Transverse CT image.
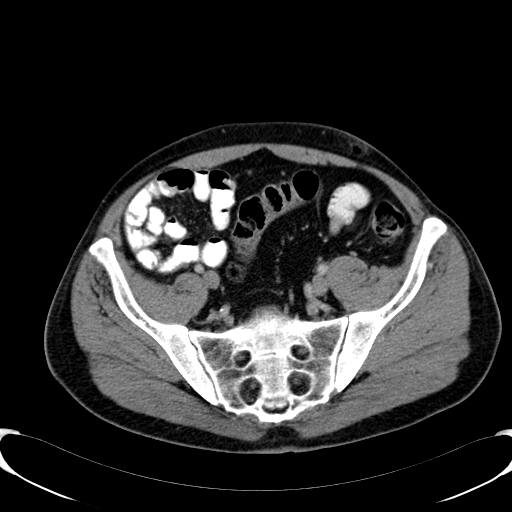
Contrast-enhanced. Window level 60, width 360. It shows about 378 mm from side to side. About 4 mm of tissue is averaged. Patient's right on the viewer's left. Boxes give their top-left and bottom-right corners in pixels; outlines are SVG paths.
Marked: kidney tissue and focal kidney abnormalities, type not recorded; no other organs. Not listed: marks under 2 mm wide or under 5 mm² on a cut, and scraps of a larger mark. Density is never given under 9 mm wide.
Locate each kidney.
The slice lies below the level of the kidney, by roughly 7 cm; no kidney tissue is cut.
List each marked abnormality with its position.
None.